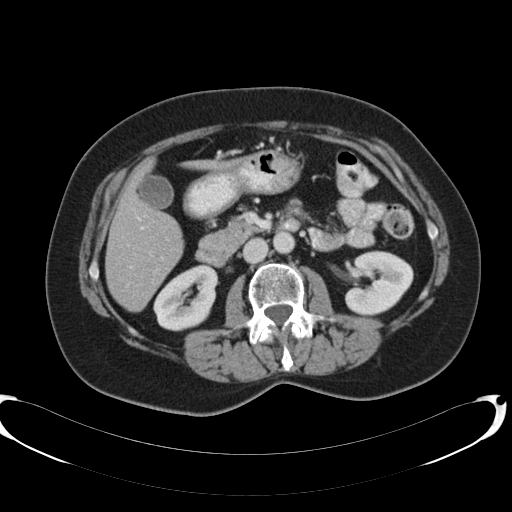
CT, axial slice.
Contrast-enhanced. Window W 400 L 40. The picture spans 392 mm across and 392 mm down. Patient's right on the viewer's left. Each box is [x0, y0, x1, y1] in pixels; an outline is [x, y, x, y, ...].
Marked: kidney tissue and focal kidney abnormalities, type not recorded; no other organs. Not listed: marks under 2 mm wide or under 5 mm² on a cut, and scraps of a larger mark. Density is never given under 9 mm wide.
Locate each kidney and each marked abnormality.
Right kidney [152, 263, 220, 332]. The left renal parenchyma is at [344, 249, 415, 318], cut through its mid portion.
No focal abnormality is marked in either kidney on this image.